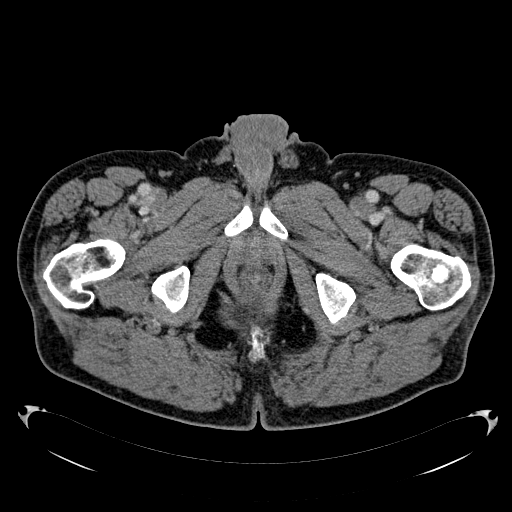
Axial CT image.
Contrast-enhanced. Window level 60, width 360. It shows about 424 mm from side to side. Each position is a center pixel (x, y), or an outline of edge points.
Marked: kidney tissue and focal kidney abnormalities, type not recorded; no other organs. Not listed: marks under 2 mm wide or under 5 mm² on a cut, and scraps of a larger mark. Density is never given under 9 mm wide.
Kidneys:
This slice is roughly 22 cm below the level of the kidney and shows no kidney.